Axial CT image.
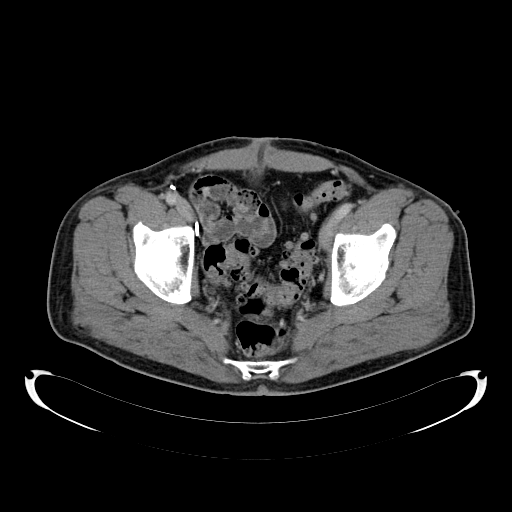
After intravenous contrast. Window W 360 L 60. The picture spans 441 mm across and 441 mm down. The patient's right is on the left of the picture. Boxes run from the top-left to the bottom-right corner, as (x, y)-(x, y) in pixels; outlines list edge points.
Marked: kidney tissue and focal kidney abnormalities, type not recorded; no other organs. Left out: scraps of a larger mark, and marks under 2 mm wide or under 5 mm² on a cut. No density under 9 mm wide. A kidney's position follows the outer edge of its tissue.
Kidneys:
The slice lies below the level of the kidneys, by roughly 12 cm; no kidney tissue is cut.